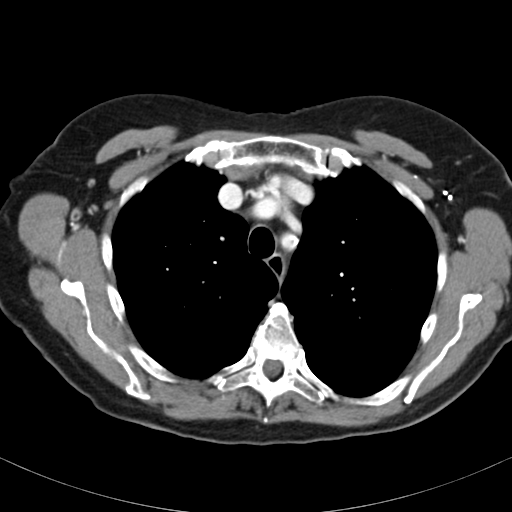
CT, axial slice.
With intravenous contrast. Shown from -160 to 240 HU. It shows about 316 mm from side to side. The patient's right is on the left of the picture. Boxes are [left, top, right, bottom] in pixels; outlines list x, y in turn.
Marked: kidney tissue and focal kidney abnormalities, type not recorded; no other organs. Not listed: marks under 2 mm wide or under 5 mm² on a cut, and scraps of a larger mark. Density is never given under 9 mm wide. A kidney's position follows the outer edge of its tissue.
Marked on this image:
This slice is roughly 14 cm above the level of the kidneys and shows no kidney.